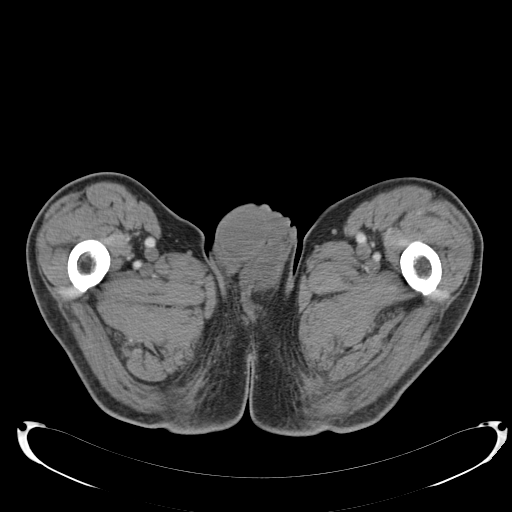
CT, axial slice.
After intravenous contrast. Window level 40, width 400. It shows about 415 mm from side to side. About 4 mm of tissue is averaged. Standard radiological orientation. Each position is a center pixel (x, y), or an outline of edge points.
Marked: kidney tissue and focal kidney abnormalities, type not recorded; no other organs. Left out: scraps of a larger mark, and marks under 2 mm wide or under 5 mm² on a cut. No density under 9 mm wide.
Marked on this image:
The slice lies below the level of the kidneys, by about 26 cm; no kidney tissue is cut.